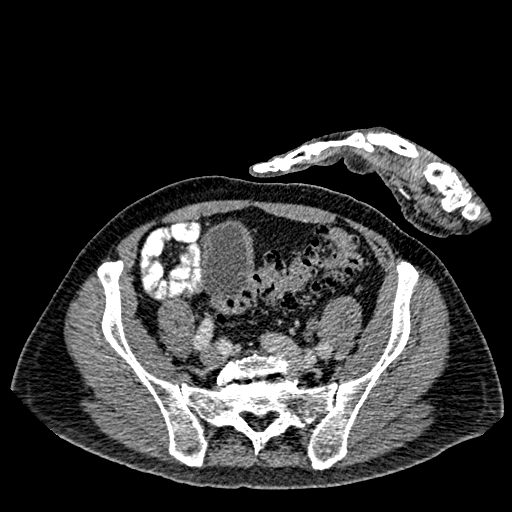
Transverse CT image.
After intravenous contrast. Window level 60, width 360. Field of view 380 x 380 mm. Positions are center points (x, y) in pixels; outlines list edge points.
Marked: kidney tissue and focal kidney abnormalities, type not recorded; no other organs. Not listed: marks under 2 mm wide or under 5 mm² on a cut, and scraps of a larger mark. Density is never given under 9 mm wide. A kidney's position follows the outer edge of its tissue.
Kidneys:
This slice is roughly 7 cm below the level of the kidney and shows no kidney.